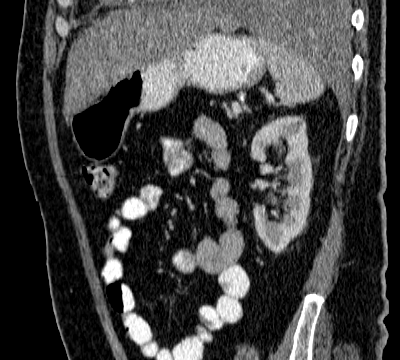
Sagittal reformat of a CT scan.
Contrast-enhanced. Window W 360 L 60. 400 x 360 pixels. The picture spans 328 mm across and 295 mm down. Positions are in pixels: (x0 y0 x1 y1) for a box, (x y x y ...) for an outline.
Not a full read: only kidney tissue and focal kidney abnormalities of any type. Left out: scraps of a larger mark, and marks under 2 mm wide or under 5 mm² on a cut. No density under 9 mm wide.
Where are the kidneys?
Left kidney tissue: outline (286 115 297 115 299 117 302 117 306 123 308 154 311 158 312 163 312 188 311 193 309 195 308 216 306 224 301 234 293 238 289 245 282 250 282 252 275 254 264 245 258 236 256 226 254 224 253 210 254 207 258 205 267 214 268 218 273 221 278 221 285 213 285 201 287 198 286 187 289 185 286 178 289 172 286 166 286 157 289 152 289 146 284 139 280 139 278 144 269 148 265 153 265 159 263 163 252 159 251 148 253 138 256 136 258 130 267 123 275 119 284 117).
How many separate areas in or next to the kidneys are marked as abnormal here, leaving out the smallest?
One.
- Focal lesion of the left kidney, at (296 121 302 127); under 5 mm on this cut.